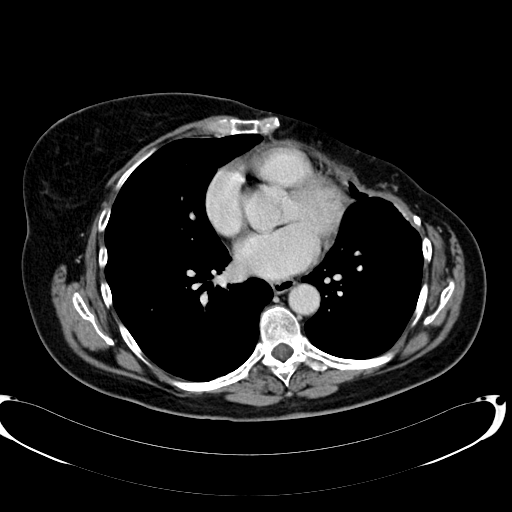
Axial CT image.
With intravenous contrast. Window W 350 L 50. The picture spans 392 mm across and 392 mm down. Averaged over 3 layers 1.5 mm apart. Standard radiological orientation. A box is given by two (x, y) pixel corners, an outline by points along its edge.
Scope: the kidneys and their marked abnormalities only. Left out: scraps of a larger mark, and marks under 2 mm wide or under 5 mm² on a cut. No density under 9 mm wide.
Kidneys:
The slice lies above the level of the kidneys, by about 11 cm; no kidney tissue is cut.